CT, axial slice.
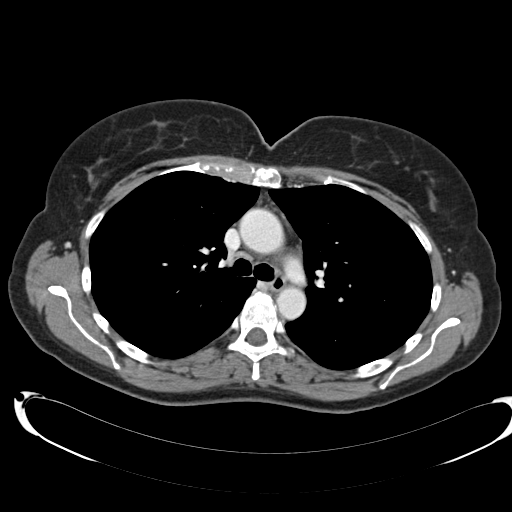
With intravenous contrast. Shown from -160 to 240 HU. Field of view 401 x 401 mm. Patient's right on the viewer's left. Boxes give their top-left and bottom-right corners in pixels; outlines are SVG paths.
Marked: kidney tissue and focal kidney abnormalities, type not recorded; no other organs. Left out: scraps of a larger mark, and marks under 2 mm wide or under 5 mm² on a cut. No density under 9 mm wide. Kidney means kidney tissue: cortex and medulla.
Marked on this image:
The slice lies above the level of the kidneys, by about 18 cm; no kidney tissue is cut.